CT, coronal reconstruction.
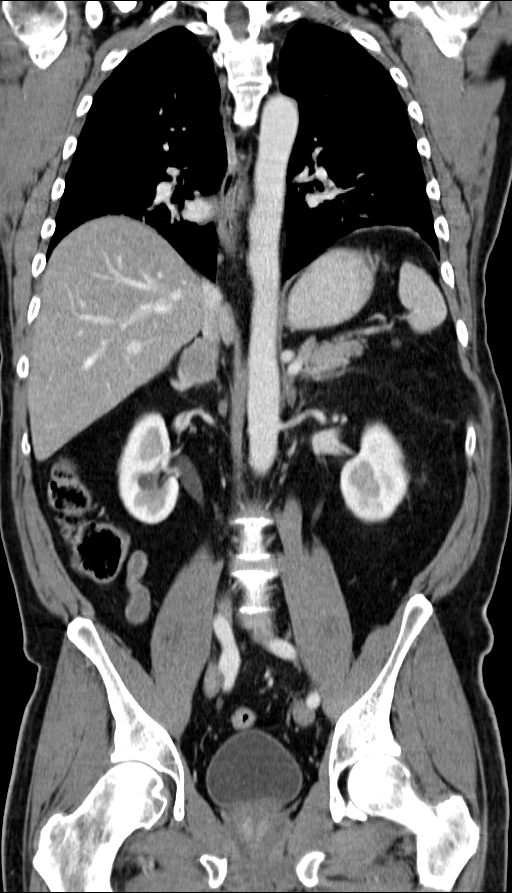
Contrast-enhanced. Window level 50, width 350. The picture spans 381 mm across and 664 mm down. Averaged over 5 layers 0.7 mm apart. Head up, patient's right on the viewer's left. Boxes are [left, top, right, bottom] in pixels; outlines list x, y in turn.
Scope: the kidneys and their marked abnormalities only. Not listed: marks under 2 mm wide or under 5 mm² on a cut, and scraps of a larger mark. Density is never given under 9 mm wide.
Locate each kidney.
Right kidney tissue: [118, 413, 181, 526]. Left kidney [339, 423, 409, 524].
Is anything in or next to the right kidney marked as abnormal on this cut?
No. No lesion is recorded in the right kidney on this cut.
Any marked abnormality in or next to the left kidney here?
No. The left kidney shows no marked lesion here.